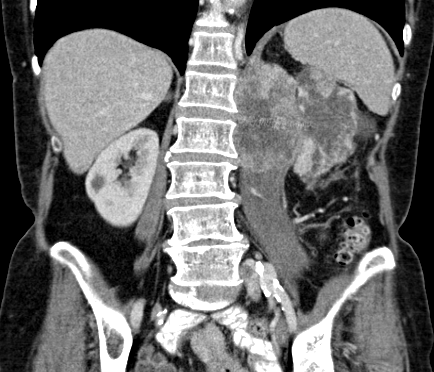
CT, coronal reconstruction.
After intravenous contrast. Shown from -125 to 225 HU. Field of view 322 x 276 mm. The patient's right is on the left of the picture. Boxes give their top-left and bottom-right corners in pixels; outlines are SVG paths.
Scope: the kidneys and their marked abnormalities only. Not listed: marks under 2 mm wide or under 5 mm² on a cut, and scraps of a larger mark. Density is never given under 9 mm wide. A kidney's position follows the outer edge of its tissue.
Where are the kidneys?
Right kidney tissue: x1=83 y1=126 x2=161 y2=229. The left renal fossa holds no kidney.
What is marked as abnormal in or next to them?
- 1.1 x 0.9 cm focal abnormality of the right kidney, lateral middle third, at x1=90 y1=175 x2=105 y2=191; attenuation near 25 HU, lower than the kidney tissue beside it (about 145 HU).